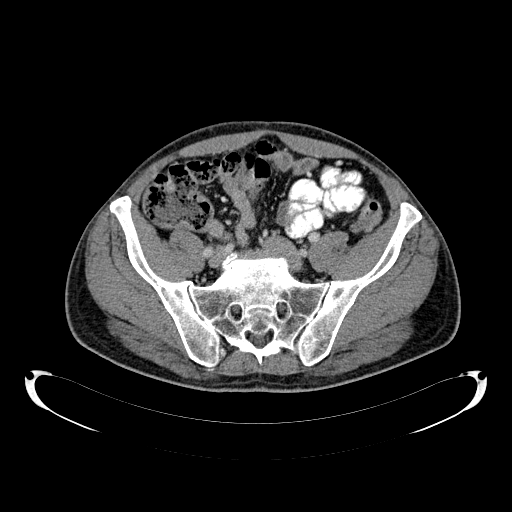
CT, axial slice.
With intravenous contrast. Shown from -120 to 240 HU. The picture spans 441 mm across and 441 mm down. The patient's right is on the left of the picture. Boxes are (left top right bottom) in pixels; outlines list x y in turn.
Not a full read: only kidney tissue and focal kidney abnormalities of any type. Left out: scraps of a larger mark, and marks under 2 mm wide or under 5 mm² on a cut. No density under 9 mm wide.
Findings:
The slice lies below the level of the kidneys, by about 7 cm; no kidney tissue is cut.